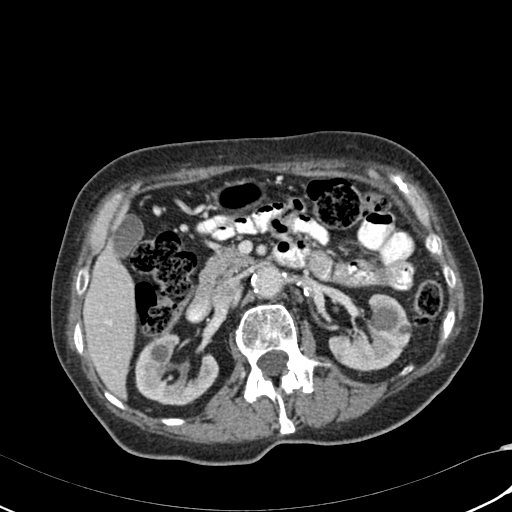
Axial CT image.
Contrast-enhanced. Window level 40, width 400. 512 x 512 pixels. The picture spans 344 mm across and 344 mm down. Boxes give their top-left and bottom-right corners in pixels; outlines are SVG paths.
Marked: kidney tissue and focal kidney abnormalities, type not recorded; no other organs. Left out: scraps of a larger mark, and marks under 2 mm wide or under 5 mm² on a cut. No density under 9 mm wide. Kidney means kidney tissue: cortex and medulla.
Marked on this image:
Right kidney tissue: outline M165 334H172L178 338V343L171 353H168V350L164 345H159L153 349L151 354L153 358L157 362L166 363L164 367L162 376L175 387L181 388L189 385L200 370L204 362V359L207 355L211 356L216 361L217 364L218 363L219 374L215 378L214 382L197 399L184 405L159 404L162 402L145 396L137 386L136 363L140 354L149 342Z. Left kidney tissue: outline M375 295H387L393 298L395 301L399 302L400 306L405 310L406 316L408 317L409 321V326L404 325L400 329V331L403 333H411V338L409 339L408 344L405 346L400 356L391 365L386 366L383 369H376L375 371H359L358 369L348 368L347 366L342 365L340 362L341 356L339 354L336 357L333 356L329 348L330 338L348 337L350 341L352 342L359 336L365 335L367 338L370 339V324L378 330L389 331L394 328L398 322V314L391 308L384 306L373 313L372 312L371 306L369 305V299Z; the slice crosses its interpolar region.
Focal abnormality of the right kidney, anterior part, 12 x 11 mm, at x1=150 y1=344 x2=169 y2=364; about 10 HU inside, near water density, darker than the nearby kidney tissue (about 105 HU).
The left kidney has a focal abnormality of 5 x 3 mm, medial part, at x1=335 y1=353 x2=342 y2=363.
Focal abnormality of the left kidney, anterior part, 20 x 17 mm, at x1=369 y1=305 x2=399 y2=332; about 30 HU inside, lower than the kidney tissue beside it (about 110 HU).
8 x 5 mm focal abnormality of the left kidney, lateral part, at x1=399 y1=324 x2=413 y2=334.